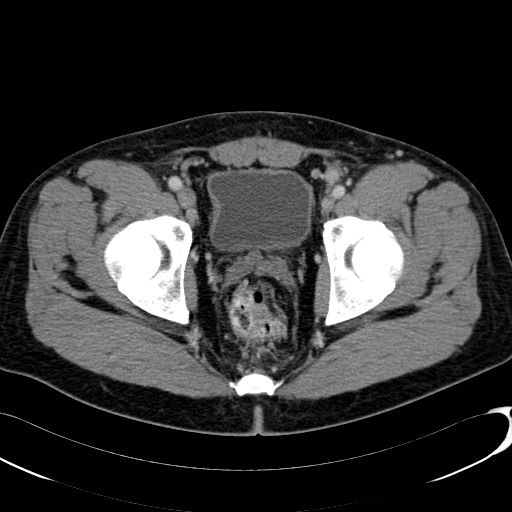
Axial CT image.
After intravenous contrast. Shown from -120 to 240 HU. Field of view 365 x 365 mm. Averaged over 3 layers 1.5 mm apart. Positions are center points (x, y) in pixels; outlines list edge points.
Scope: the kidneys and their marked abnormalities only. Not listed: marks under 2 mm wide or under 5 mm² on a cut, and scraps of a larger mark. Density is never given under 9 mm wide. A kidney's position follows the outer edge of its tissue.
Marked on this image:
This slice is about 18 cm below the level of the kidneys and shows no kidney.